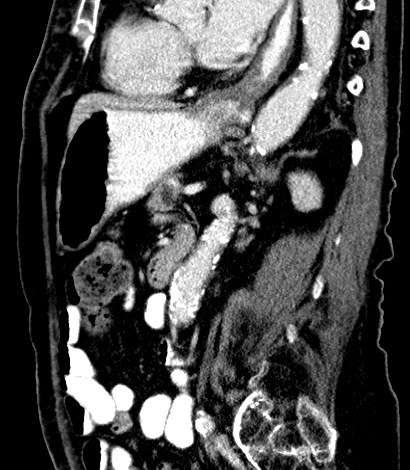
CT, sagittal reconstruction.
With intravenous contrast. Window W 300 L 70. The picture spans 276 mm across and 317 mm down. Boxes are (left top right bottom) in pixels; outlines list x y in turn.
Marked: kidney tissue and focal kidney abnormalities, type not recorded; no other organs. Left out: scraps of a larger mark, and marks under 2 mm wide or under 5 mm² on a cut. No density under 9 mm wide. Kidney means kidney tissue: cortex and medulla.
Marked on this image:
Left kidney (284 168 325 214).
The left kidney shows no marked focal lesion here.